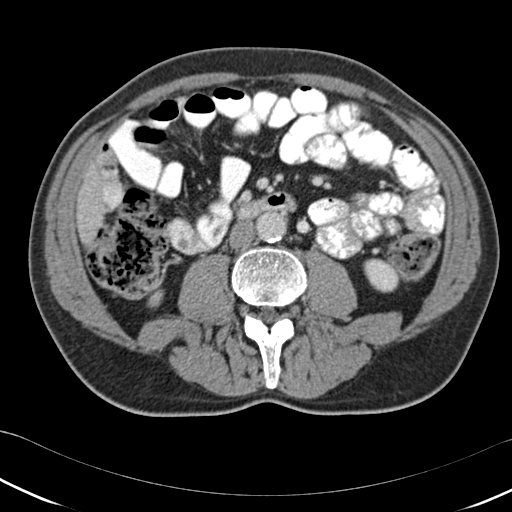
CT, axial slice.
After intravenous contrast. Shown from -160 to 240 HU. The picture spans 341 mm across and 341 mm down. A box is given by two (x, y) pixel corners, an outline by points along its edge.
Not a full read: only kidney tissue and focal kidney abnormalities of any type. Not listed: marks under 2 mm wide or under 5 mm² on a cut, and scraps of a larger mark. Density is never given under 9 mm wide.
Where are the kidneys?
The right renal parenchyma is at (148, 288)-(166, 308). Left kidney (363, 256)-(400, 293), at the level of its lower third.
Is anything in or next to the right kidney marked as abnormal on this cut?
No. The right kidney shows no marked focal lesion here.
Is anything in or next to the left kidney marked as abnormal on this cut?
No. No focal lesion is recorded in the left kidney on this cut.